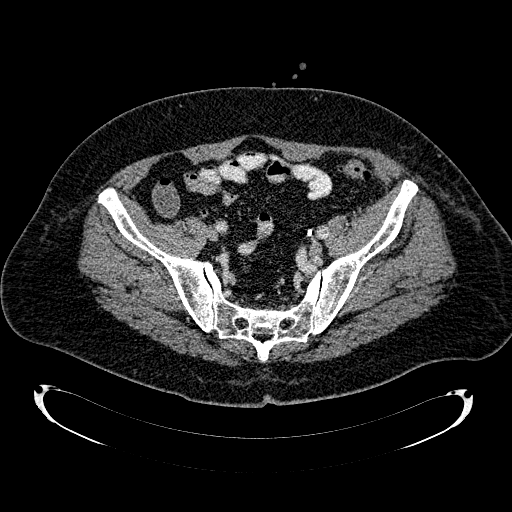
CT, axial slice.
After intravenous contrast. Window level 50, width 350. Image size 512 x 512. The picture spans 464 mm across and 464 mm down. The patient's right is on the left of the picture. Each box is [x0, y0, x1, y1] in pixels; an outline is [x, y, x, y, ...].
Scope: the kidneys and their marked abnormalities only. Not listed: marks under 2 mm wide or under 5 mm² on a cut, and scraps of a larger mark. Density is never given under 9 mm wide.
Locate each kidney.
This slice is roughly 12 cm below the level of the kidneys and shows no kidney.
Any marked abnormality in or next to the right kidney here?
No.
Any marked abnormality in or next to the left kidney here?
No.